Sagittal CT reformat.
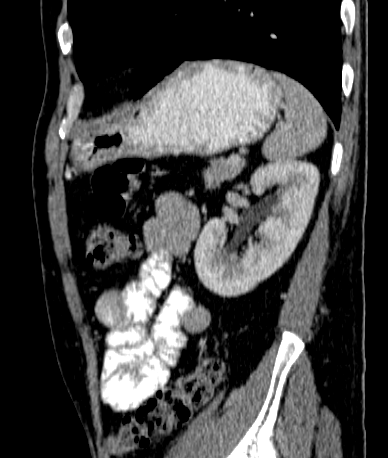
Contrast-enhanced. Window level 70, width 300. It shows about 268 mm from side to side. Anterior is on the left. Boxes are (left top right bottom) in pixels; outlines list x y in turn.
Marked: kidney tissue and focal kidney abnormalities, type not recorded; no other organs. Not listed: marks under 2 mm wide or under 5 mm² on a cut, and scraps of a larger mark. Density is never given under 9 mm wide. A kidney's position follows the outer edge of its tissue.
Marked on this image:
Left kidney tissue: (192 159 322 299).
No focal abnormality is marked in the left kidney on this image.